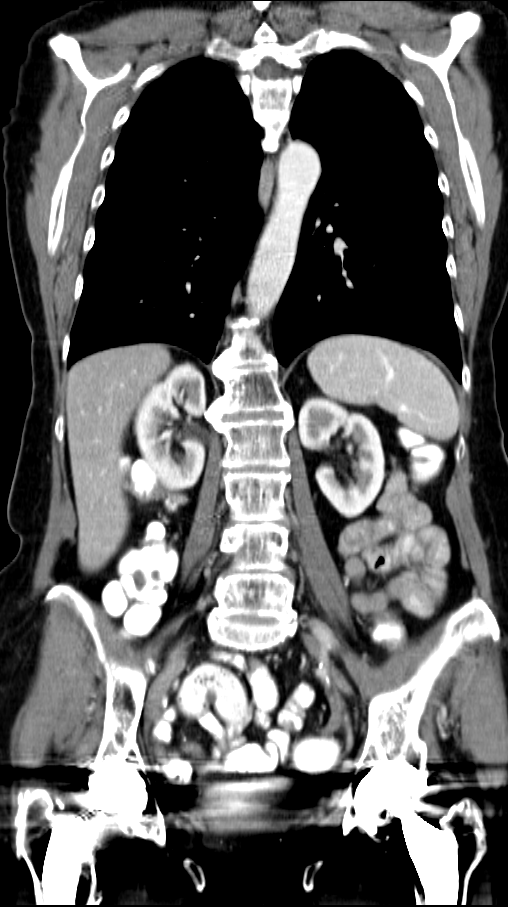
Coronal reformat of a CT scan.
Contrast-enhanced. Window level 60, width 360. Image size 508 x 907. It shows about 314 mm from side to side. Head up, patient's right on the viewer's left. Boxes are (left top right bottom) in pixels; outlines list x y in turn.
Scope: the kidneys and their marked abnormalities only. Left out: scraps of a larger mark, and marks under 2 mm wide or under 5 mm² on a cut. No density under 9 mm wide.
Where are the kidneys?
Right kidney tissue: (134 363 208 492). The left renal parenchyma is at (297 396 386 520).
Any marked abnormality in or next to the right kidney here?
No. No abnormality is recorded in the right kidney on this cut.
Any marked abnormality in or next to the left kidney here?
No. No focal abnormality is marked in the left kidney on this image.